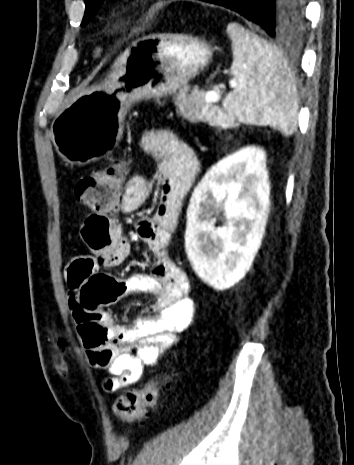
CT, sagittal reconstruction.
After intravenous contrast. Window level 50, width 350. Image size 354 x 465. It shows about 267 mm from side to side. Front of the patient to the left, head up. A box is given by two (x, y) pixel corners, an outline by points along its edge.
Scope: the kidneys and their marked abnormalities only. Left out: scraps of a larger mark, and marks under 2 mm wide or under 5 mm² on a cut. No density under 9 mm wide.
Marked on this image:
Left kidney tissue: outline (248, 146) (261, 149) (265, 154) (270, 192) (270, 206) (267, 223) (265, 225) (263, 238) (261, 240) (260, 246) (250, 269) (243, 278) (232, 287) (218, 291) (202, 281) (194, 271) (187, 257) (185, 250) (187, 211) (191, 196) (196, 186) (206, 172) (220, 160) (239, 149).
No focal lesion is recorded in the left kidney on this cut.